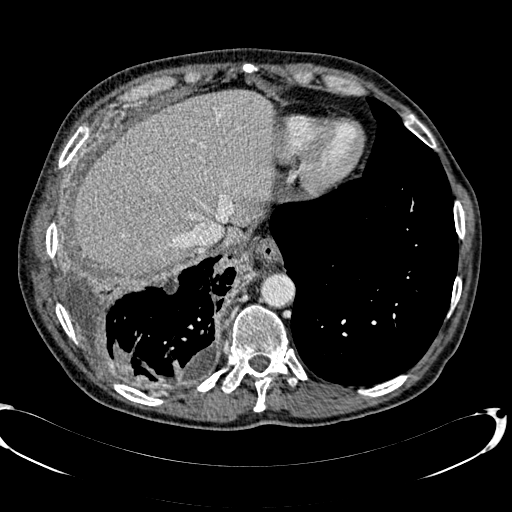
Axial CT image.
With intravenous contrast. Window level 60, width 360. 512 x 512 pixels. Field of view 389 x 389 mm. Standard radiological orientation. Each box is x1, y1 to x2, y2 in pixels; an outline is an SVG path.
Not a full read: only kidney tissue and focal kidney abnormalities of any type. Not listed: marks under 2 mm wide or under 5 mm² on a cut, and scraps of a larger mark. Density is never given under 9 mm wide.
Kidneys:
No kidney is on this slice, which lies about 5 cm above the level of the kidney.